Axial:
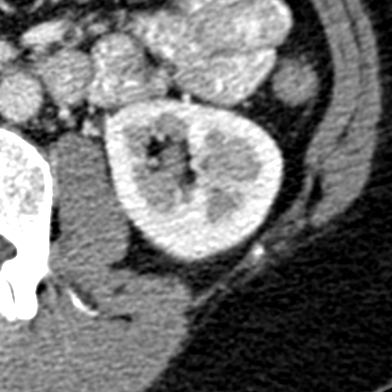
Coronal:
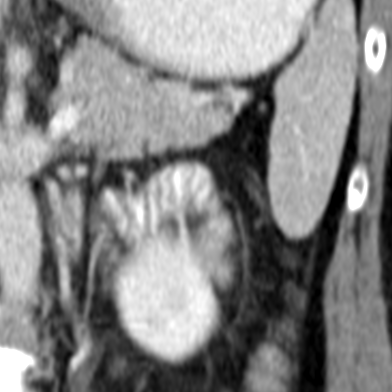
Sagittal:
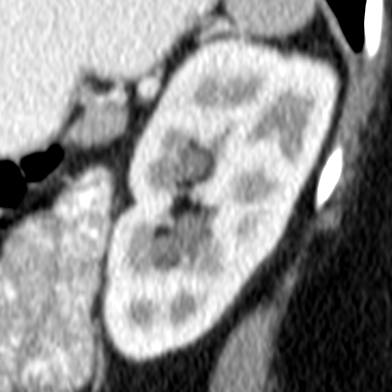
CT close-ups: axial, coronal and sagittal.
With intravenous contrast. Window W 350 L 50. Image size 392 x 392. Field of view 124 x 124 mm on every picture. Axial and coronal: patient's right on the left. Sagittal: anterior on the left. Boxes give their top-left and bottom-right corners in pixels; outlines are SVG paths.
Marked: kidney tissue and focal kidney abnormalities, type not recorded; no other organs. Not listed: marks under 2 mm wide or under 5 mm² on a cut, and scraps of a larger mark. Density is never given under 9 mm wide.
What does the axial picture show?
The left renal parenchyma is at x1=101 y1=97 x2=287 y2=262.
The left kidney shows no marked focal lesion here.
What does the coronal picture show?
The left renal parenchyma is at x1=112 y1=239 x2=221 y2=364.
The left kidney shows no marked focal lesion here.
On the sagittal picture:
Left kidney tissue: x1=100 y1=39 x2=340 y2=364.
The left kidney shows no marked focal lesion here.